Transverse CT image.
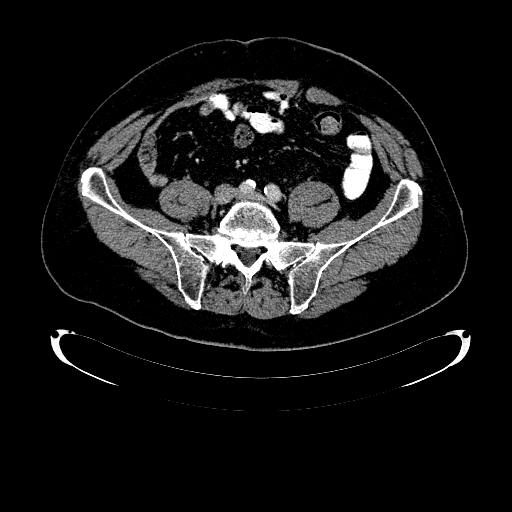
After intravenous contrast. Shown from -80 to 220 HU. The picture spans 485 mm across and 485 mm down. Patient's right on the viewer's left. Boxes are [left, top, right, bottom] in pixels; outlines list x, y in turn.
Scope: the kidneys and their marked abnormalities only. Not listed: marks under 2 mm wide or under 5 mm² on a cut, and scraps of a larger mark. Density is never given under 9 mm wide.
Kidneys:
This slice is roughly 5 cm below the level of the kidneys and shows no kidney.